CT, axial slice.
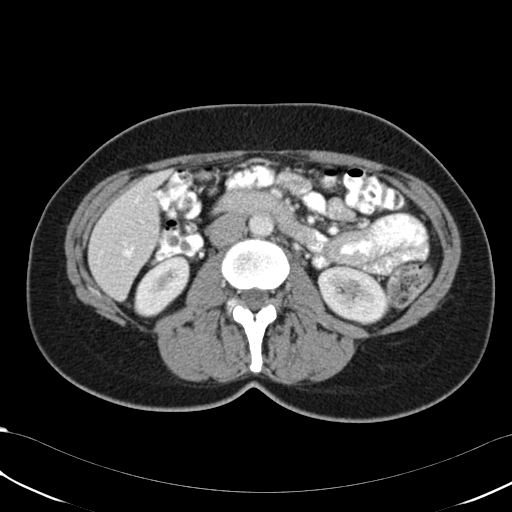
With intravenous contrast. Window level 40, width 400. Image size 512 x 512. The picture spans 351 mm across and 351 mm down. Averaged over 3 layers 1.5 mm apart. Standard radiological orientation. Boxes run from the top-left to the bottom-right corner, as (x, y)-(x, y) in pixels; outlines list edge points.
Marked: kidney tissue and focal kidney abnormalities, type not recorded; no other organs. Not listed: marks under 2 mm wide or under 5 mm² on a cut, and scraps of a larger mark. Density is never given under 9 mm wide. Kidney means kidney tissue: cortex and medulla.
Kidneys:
The right renal parenchyma is at (134, 256)-(190, 319); the slice crosses its lower third. Left kidney tissue: (316, 265)-(390, 326), at the level of its lower third.
No focal abnormality is marked in either kidney on this image.